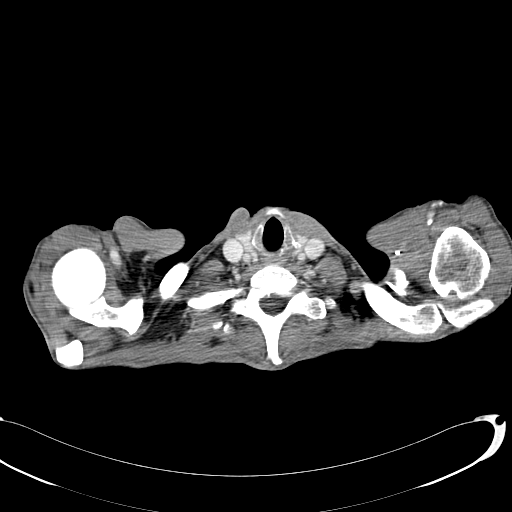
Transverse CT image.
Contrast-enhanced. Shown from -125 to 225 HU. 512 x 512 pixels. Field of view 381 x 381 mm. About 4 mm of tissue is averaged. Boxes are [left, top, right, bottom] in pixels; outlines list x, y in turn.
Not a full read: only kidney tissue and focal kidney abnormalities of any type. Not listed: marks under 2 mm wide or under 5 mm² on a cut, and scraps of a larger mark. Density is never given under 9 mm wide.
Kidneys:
This slice is about 33 cm above the level of the kidney and shows no kidney.